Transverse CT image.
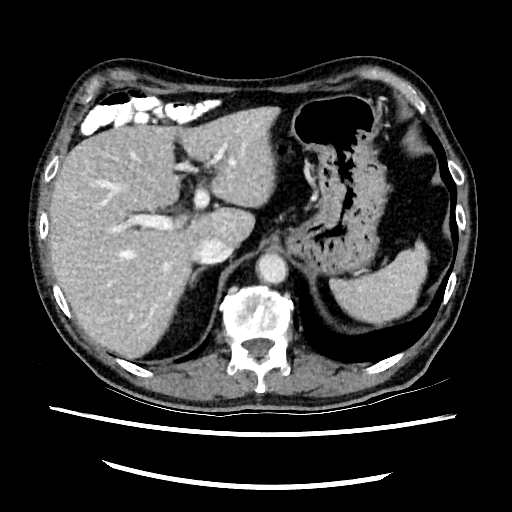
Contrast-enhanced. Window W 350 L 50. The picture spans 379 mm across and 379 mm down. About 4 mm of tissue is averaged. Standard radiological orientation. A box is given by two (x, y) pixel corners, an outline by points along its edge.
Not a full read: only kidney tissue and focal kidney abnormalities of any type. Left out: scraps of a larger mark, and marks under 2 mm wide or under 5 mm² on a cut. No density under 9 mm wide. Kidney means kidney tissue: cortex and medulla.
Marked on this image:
The slice lies above the level of the kidneys, by less than 3 cm; no kidney tissue is cut.